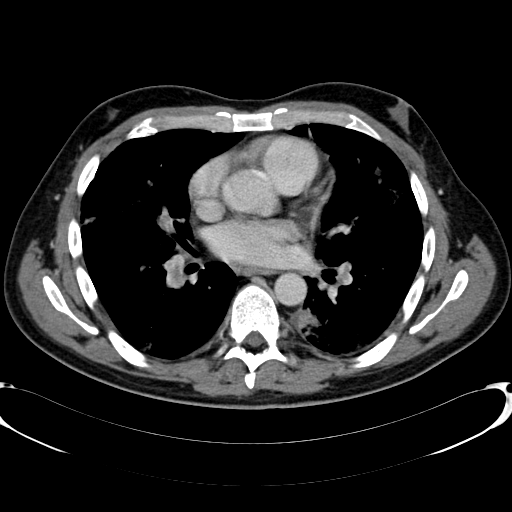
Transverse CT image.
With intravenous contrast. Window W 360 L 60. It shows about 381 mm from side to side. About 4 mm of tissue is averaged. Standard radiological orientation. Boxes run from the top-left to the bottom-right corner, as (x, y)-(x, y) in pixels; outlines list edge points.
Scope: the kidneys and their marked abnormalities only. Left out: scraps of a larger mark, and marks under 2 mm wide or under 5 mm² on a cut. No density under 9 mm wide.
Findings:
This slice is roughly 11 cm above the level of the kidneys and shows no kidney.